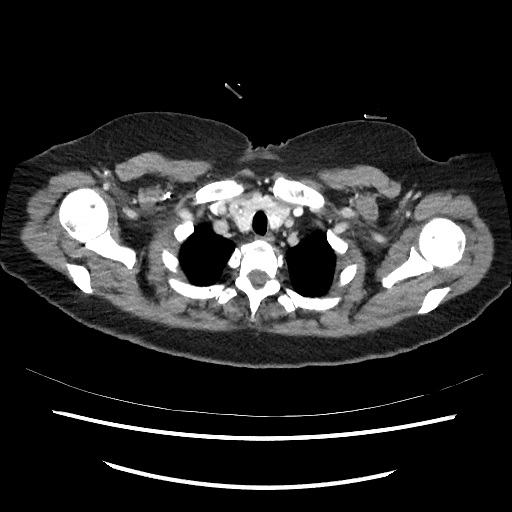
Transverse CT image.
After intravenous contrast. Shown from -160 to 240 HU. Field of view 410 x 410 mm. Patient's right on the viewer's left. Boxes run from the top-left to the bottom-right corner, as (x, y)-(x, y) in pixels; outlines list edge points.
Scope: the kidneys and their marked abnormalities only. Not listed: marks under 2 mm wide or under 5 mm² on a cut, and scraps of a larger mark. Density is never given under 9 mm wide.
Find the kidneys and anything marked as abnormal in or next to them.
No kidney is on this slice, which lies roughly 23 cm above the level of the kidneys.